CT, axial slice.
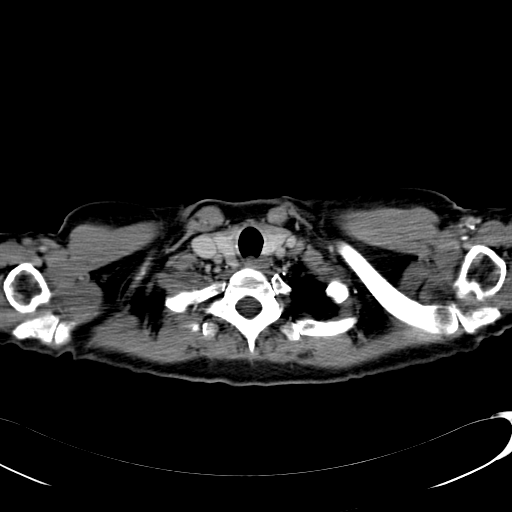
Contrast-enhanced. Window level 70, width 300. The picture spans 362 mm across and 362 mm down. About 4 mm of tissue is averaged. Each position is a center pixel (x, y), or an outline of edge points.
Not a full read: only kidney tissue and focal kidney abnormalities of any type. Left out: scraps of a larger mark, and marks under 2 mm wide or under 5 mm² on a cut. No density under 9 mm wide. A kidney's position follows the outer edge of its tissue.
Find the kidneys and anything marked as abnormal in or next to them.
No kidney is on this slice, which lies about 22 cm above the level of the kidneys.